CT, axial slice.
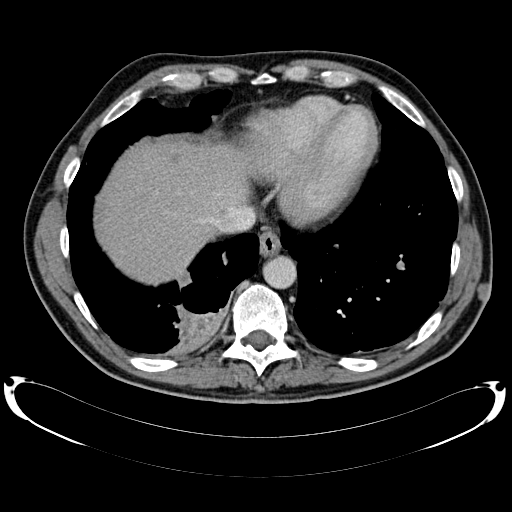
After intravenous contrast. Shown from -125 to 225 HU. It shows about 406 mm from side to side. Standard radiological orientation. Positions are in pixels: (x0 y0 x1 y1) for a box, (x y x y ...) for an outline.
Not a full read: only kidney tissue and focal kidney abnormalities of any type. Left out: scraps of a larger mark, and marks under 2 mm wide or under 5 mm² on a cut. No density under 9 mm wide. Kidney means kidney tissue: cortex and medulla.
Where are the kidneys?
No kidney is on this slice, which lies roughly 6 cm above the level of the kidneys.
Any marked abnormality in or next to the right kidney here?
No.
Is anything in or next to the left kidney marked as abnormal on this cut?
No.